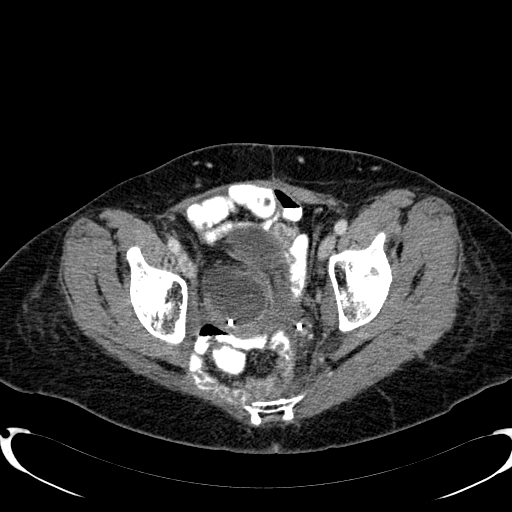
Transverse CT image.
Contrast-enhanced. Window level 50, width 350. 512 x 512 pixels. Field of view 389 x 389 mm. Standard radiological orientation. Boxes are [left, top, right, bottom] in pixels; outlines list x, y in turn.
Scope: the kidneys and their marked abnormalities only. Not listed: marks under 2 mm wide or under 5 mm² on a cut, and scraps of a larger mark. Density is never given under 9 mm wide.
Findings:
No kidney is on this slice, which lies roughly 15 cm below the level of the kidneys.